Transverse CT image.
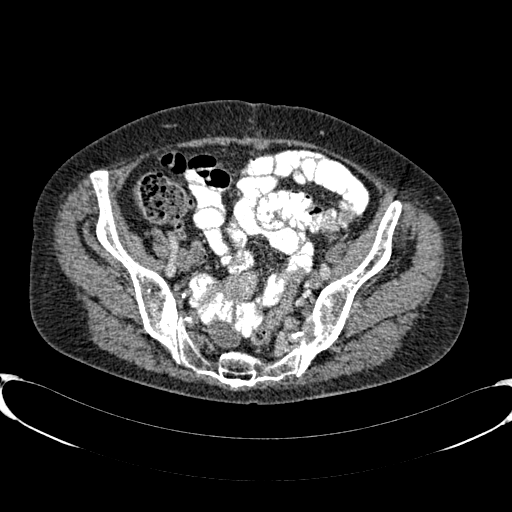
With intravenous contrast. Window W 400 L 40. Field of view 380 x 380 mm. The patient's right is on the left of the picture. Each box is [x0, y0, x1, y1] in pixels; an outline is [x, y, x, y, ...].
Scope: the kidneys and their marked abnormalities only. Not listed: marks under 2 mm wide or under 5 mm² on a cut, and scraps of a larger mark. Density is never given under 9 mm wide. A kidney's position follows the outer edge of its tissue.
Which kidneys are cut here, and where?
The slice lies below the level of the kidney, by roughly 6 cm; no kidney tissue is cut.
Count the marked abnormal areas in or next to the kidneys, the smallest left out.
None.